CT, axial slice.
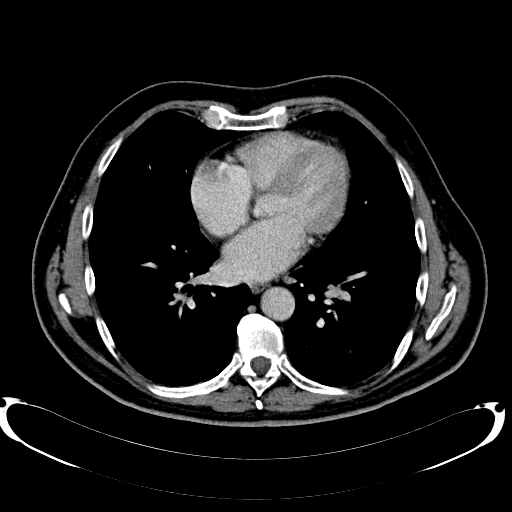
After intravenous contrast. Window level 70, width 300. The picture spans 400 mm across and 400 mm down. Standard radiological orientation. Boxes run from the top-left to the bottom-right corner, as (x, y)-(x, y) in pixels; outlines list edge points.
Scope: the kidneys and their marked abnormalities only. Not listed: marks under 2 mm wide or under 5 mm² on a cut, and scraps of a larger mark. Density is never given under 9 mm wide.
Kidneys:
No kidney is on this slice, which lies roughly 9 cm above the level of the kidneys.